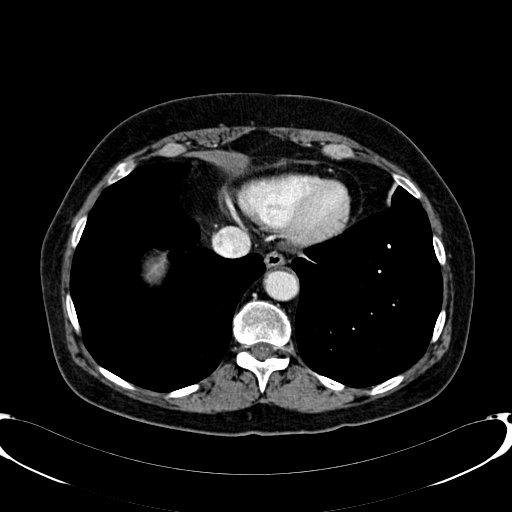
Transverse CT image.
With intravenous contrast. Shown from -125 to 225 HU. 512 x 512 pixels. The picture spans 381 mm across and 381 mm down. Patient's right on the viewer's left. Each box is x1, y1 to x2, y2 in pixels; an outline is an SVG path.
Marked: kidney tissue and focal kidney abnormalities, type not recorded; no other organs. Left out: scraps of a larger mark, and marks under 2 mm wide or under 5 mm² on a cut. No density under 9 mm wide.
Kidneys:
The slice lies above the level of the kidney, by about 4 cm; no kidney tissue is cut.